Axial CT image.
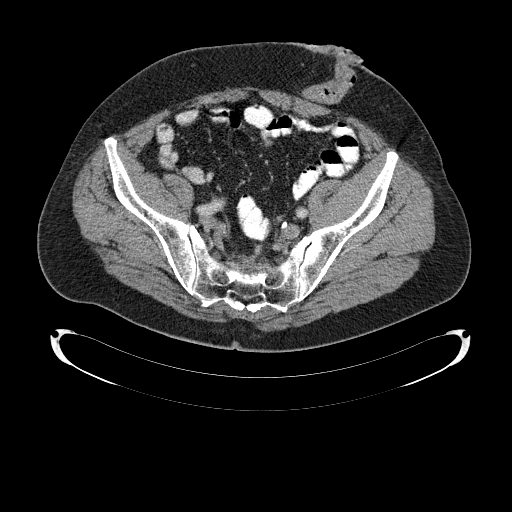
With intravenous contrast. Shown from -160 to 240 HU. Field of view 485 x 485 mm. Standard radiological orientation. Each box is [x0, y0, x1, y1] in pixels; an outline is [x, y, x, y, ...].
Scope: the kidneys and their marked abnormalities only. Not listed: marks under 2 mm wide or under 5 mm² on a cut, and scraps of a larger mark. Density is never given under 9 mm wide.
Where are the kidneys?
No kidney is on this slice, which lies about 9 cm below the level of the kidneys.
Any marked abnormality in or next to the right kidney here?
No.
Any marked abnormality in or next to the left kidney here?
No.